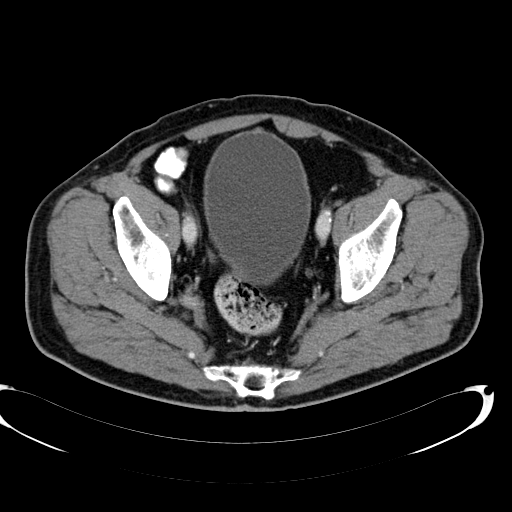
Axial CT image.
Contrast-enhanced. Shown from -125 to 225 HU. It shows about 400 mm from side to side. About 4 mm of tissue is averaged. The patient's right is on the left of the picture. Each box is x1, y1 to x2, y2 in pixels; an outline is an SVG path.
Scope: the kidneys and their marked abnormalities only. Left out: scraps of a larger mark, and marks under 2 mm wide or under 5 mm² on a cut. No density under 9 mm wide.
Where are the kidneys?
This slice is roughly 12 cm below the level of the kidney and shows no kidney.
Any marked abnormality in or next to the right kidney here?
No.
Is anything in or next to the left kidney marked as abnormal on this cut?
No.